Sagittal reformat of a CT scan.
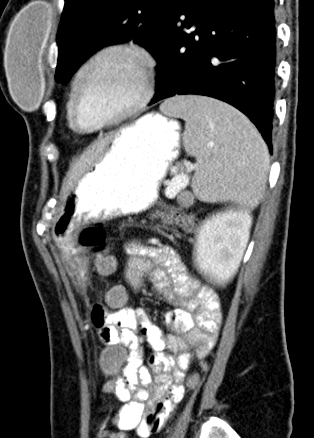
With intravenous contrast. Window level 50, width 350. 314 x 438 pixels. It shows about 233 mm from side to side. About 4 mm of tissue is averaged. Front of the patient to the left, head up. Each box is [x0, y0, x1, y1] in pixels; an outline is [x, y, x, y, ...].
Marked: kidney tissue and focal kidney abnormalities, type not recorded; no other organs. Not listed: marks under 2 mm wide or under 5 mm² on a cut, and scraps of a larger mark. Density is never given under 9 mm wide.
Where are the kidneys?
Left kidney tissue: [192, 206, 254, 287].
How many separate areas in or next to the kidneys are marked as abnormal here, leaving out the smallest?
None.
The left kidney shows no marked lesion here.